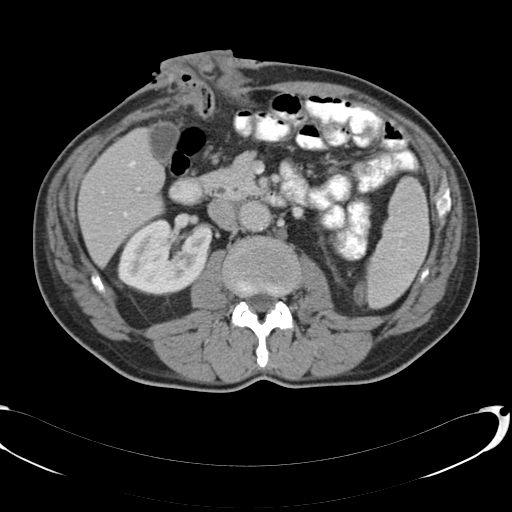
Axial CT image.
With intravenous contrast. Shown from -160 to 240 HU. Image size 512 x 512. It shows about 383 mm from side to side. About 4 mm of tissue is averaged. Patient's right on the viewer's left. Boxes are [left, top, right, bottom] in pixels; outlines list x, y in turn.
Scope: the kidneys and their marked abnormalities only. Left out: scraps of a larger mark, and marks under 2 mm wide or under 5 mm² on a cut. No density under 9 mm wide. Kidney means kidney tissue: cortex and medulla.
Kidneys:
Right kidney [117, 219, 215, 297], at the level of its interpolar region. No left kidney on this image.